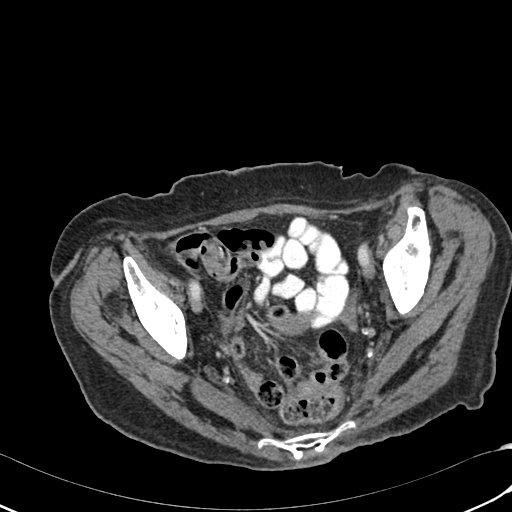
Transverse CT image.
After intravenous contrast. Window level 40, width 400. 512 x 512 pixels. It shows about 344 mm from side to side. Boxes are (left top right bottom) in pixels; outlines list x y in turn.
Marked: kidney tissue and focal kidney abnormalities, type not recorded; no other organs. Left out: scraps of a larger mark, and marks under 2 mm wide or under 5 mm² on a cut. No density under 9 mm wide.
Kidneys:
The slice lies below the level of the kidneys, by roughly 12 cm; no kidney tissue is cut.